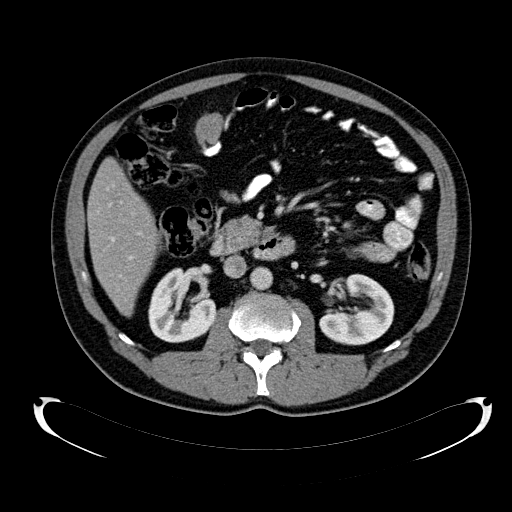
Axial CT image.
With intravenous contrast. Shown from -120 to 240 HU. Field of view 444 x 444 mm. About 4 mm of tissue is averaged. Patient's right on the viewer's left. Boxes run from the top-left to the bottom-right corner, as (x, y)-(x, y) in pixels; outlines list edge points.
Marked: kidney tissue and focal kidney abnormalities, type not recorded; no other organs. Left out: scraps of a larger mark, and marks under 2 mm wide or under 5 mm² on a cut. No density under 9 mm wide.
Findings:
Right kidney tissue: outline (177, 268) (182, 269) (183, 271) (184, 284) (178, 292) (172, 296) (172, 302) (170, 304) (172, 305) (169, 309) (177, 318) (182, 319) (198, 302) (204, 299) (211, 299) (216, 304) (216, 316) (212, 325) (204, 334) (194, 339) (186, 341) (166, 342) (158, 338) (151, 330) (149, 324) (149, 306) (151, 297) (157, 284) (169, 272), at the level of its mid portion. Left kidney tissue: outline (353, 274) (362, 274) (376, 281) (388, 292) (394, 305) (393, 321) (387, 331) (379, 338) (369, 343) (360, 345) (349, 345) (334, 341) (328, 338) (323, 333) (320, 327) (320, 319) (324, 315) (354, 315) (360, 311) (365, 311) (373, 307) (372, 301) (368, 297) (366, 297) (365, 294) (349, 293) (347, 278), at the level of its mid portion.
No focal abnormality is marked in either kidney on this image.